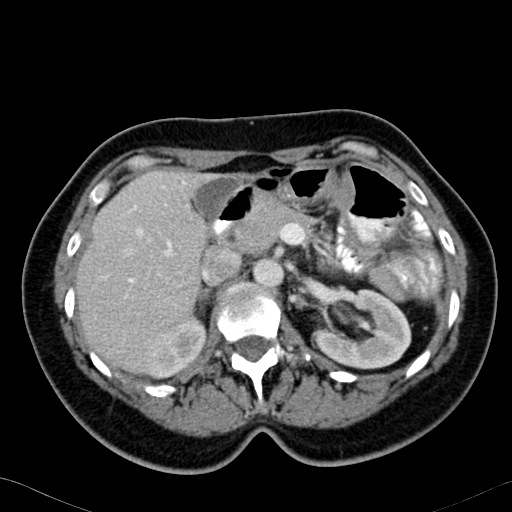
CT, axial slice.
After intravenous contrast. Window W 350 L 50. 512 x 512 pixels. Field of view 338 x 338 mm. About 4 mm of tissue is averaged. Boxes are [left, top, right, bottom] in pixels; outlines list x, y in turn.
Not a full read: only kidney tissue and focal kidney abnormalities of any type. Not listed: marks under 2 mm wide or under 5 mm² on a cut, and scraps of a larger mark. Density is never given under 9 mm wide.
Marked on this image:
The right renal parenchyma is at [144, 319, 208, 381]; the slice crosses its upper pole. Left kidney tissue: [314, 288, 413, 370], at the level of its interpolar region.
No focal abnormality is recorded in either kidney on this cut.